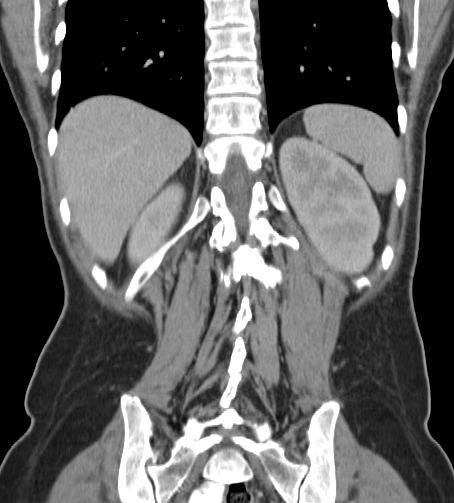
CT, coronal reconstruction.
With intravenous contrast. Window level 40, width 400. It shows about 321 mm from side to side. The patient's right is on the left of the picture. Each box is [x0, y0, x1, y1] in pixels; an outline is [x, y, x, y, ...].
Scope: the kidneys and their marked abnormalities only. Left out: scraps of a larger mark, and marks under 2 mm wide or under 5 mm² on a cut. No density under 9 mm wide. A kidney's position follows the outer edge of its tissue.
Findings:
The right renal parenchyma is at [126, 183, 184, 266]. Left kidney tissue: [278, 135, 382, 276].
No focal abnormality is marked in either kidney on this image.